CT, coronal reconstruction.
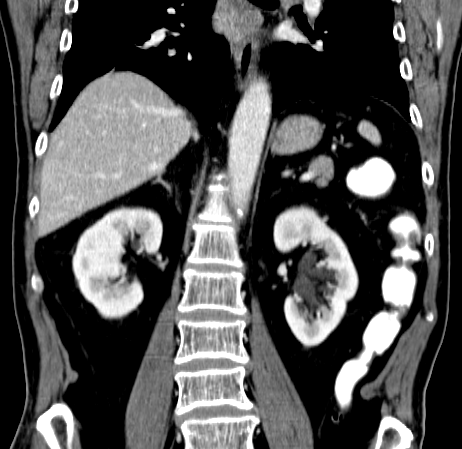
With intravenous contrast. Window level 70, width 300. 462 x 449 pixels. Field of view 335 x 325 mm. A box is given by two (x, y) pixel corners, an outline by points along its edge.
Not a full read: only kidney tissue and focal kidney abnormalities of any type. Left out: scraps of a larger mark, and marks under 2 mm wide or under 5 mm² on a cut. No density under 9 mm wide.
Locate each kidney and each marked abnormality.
The right renal parenchyma is at (71, 207)-(165, 320). Left kidney tissue: (271, 206)-(360, 350).
No focal abnormality is marked in either kidney on this image.